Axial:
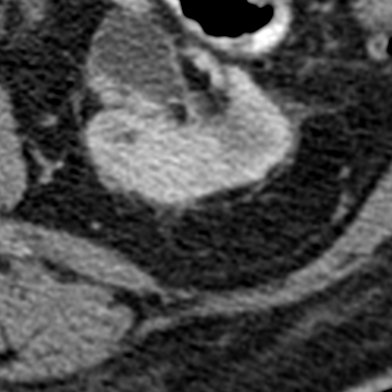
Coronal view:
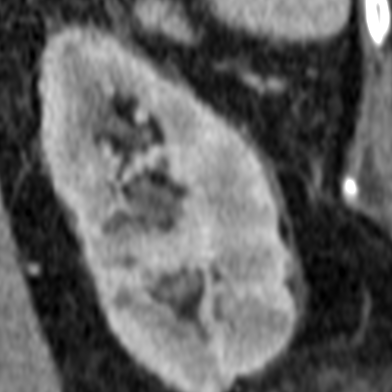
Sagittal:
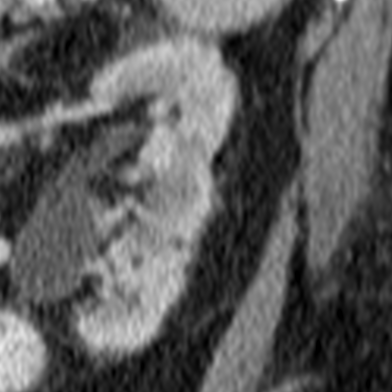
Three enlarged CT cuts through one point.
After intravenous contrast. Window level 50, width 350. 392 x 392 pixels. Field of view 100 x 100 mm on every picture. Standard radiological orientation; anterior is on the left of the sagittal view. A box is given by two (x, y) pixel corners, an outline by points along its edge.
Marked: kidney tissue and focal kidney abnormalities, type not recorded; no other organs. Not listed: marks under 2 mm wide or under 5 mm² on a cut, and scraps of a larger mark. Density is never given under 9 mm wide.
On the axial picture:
The left renal parenchyma is at (81, 62)-(297, 210).
| Finding and side | Description | Size on this cut | Attenuation | Position |
|---|---|---|---|---|
| focal abnormality, left kidney | medial part | 0.8 x 0.4 cm | - | (109, 129)-(143, 146) |
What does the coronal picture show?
The left renal parenchyma is at (37, 19)-(301, 391).
| Finding and side | Description | Size on this cut | Attenuation | Position |
|---|---|---|---|---|
| focal abnormality, left kidney | medial interpolar region | 0.8 x 0.5 cm | - | (97, 219)-(130, 240) |
| focal abnormality, left kidney | medial interpolar region | 0.7 x 0.4 cm | - | (110, 254)-(142, 272) |
| focal abnormality, left kidney | under 5 mm on this cut | - | - | (115, 290)-(133, 306) |
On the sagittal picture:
The left renal parenchyma is at (72, 30)-(239, 359).
| Finding and side | Description | Size on this cut | Attenuation | Position |
|---|---|---|---|---|
| focal abnormality, left kidney | - | 0.7 x 0.4 cm | - | (111, 285)-(141, 306) |
| focal abnormality, left kidney | smaller than 5 mm in this plane | - | - | (130, 255)-(145, 270) |
| focal abnormality, left kidney | smaller than 5 mm in this plane | - | - | (169, 233)-(186, 253) |
Axial (109, 129)-(143, 146), coronal (110, 254)-(142, 272) and sagittal (130, 255)-(145, 270) show the same focal abnormality: left kidney, medial interpolar region, transverse 8 mm, AP 3 mm, craniocaudal 4 mm.